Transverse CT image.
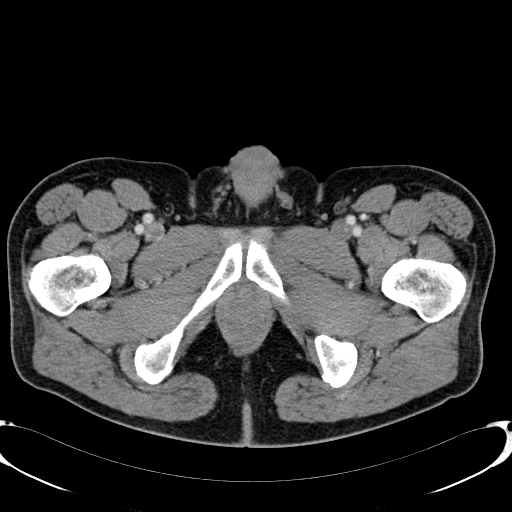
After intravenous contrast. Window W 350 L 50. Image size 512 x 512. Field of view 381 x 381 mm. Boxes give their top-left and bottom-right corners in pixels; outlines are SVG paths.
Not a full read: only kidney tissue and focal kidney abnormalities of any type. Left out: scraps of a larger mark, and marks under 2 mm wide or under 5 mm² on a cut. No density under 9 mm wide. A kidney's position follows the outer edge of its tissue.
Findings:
No kidney is on this slice, which lies about 25 cm below the level of the kidneys.